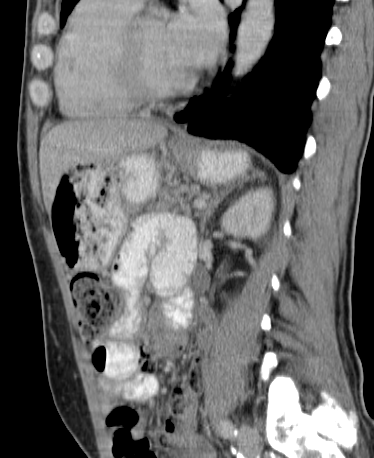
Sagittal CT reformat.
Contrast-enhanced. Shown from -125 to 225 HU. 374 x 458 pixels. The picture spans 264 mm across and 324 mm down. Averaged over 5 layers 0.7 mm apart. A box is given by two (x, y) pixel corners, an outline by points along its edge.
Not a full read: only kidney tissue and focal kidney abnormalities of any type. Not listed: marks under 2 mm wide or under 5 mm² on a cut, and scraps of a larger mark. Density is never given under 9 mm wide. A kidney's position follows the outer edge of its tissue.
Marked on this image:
Left kidney tissue: (219, 186)-(276, 243).
Abnormality of the left kidney, at (257, 236)-(272, 247); seen only at its margin on this cut.